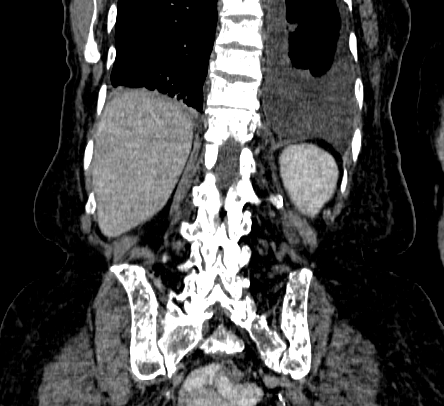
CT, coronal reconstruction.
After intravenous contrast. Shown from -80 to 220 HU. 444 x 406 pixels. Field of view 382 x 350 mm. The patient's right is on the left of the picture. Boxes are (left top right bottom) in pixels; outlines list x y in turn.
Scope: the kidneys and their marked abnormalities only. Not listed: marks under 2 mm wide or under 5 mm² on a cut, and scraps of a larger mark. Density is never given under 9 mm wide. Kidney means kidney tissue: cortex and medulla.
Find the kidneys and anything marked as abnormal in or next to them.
The right kidney is not seen on this cut. Left kidney (277 141 340 220).
The left kidney shows no marked lesion here.